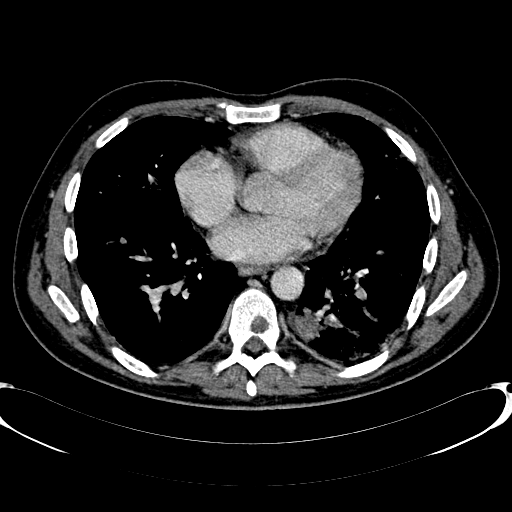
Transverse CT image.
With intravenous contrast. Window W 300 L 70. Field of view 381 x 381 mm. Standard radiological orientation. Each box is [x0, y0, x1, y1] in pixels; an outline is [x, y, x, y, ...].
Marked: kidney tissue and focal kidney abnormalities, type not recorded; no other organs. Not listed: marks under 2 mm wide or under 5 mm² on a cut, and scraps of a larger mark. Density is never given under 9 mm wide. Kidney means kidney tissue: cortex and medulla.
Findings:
No kidney is on this slice, which lies about 9 cm above the level of the kidneys.